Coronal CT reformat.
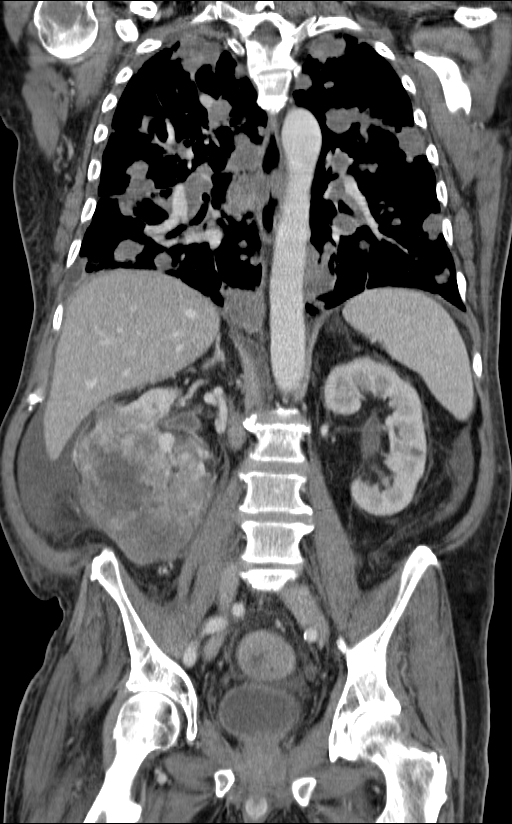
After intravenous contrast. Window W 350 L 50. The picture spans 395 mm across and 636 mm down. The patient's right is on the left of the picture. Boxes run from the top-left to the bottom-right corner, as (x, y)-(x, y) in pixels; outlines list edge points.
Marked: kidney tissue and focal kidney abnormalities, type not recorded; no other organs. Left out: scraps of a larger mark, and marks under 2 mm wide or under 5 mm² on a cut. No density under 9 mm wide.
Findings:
Right kidney tissue: in two parts, outline (153, 388) (175, 388) (179, 392) (178, 397) (171, 405) (167, 414) (162, 417) (157, 423) (161, 429) (160, 432) (148, 428) (142, 428) (141, 420) (144, 418) (144, 416) (142, 414) (127, 409) (129, 404) (134, 402) (146, 391) and outline (175, 441) (189, 452) (195, 455) (200, 455) (202, 457) (206, 457) (204, 465) (208, 469) (206, 472) (196, 472) (196, 468) (199, 464) (197, 461) (178, 461) (177, 455) (179, 450) (178, 449) (173, 449) (172, 447) (172, 444). Left kidney tissue: outline (360, 357) (366, 357) (375, 360) (379, 363) (388, 365) (413, 387) (420, 398) (426, 441) (425, 468) (423, 475) (416, 487) (411, 503) (402, 511) (394, 515) (370, 515) (355, 503) (351, 495) (351, 484) (356, 478) (367, 480) (369, 483) (374, 484) (381, 489) (384, 488) (386, 482) (390, 483) (392, 481) (392, 474) (386, 464) (386, 458) (390, 452) (390, 439) (388, 431) (386, 429) (386, 419) (393, 413) (393, 408) (390, 404) (390, 400) (388, 398) (382, 398) (380, 396) (376, 396) (369, 392) (367, 392) (364, 395) (364, 399) (359, 410) (355, 414) (350, 415) (333, 414) (331, 411) (328, 410) (325, 404) (325, 382) (332, 369) (338, 365) (348, 363).
[{"finding": "focal abnormality", "kidney": "right", "size": "134 x 111 mm", "density": "attenuation near 50 HU, lower than the kidney tissue beside it (about 90 HU)", "location": "outline (104, 401) (122, 403) (129, 410) (143, 414) (144, 419) (141, 421) (141, 426) (143, 428) (149, 428) (152, 430) (156, 430) (158, 432) (170, 432) (173, 434) (175, 441) (172, 446) (174, 449) (180, 450) (178, 452) (177, 456) (177, 459) (179, 461) (198, 461) (199, 464) (196, 469) (197, 472) (214, 471) (216, 475) (216, 481) (214, 483) (213, 487) (214, 492) (211, 495) (215, 501) (206, 506) (211, 508) (206, 515) (200, 519) (202, 520) (202, 525) (199, 529) (202, 532) (191, 539) (189, 544) (183, 548) (183, 552) (175, 560) (158, 562) (156, 564) (134, 564) (115, 544) (114, 539) (112, 537) (109, 537) (104, 531) (101, 531) (97, 525) (80, 521) (80, 515) (78, 513) (74, 513) (75, 508) (78, 507) (81, 502) (78, 486) (82, 479) (81, 475) (77, 471) (78, 468) (74, 464) (74, 442) (79, 434) (78, 430) (82, 428) (93, 428) (95, 426) (95, 413) (98, 406)"},
{"finding": "focal abnormality", "kidney": "left", "size": "6 x 4 mm", "location": "(411, 448)-(421, 456)"}]